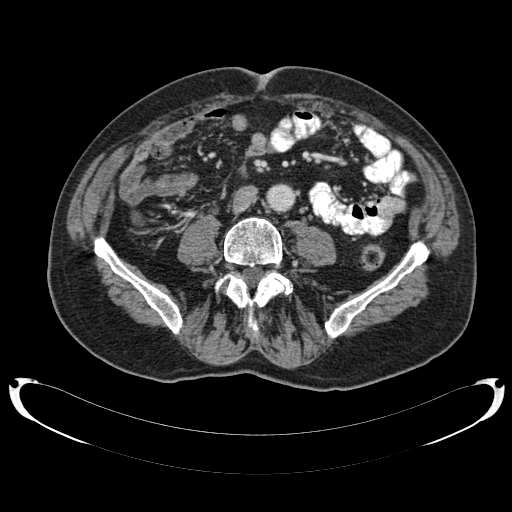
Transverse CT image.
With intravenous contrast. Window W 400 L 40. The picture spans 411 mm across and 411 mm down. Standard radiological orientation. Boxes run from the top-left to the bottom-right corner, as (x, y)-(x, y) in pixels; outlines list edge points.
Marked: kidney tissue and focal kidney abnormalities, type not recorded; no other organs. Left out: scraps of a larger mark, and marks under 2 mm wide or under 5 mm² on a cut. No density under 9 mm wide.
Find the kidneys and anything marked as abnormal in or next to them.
The slice lies below the level of the kidneys, by less than 3 cm; no kidney tissue is cut.